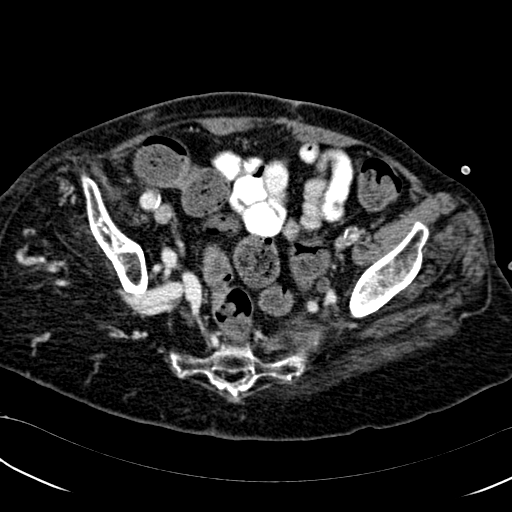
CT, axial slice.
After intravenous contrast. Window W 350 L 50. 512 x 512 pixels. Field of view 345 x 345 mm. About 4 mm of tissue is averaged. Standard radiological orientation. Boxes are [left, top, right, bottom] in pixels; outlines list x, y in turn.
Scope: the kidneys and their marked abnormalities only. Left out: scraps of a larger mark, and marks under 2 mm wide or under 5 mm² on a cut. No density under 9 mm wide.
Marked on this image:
This slice is roughly 13 cm below the level of the kidney and shows no kidney.